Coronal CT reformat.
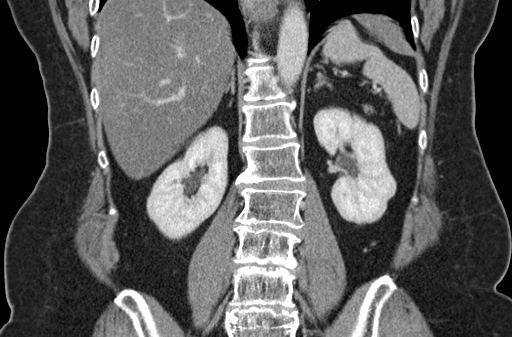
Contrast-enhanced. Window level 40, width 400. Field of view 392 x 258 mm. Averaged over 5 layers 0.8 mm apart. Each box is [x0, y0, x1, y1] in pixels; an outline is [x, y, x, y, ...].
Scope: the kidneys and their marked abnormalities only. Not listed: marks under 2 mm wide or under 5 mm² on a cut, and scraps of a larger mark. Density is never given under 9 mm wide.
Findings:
Right kidney tissue: [145, 125, 230, 241]. Left kidney tissue: [312, 107, 398, 225].
No focal abnormality is recorded in either kidney on this cut.